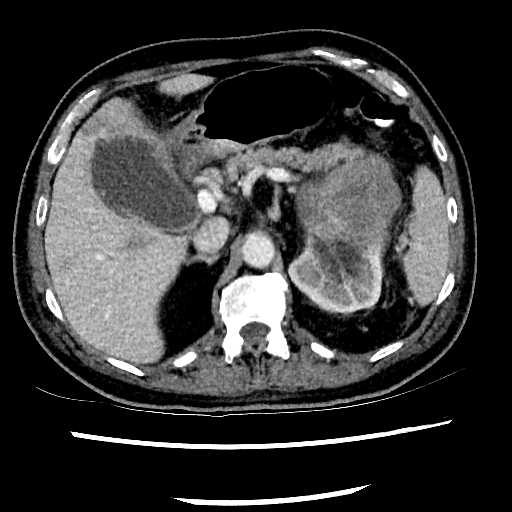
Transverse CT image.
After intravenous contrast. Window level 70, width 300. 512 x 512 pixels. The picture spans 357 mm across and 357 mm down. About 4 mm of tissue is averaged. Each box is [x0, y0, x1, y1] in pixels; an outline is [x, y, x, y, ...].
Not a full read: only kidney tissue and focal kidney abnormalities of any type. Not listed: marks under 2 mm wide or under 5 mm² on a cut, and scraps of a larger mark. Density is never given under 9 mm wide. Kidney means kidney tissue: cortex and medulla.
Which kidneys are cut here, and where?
This cut lies at the very end of the right kidney. Left kidney tissue: outline [309, 228, 316, 233, 327, 238, 338, 241, 351, 242, 364, 251, 375, 253, 383, 248, 384, 249, 383, 260, 381, 262, 381, 266, 383, 268, 383, 280, 381, 282, 381, 295, 379, 303, 375, 305, 373, 308, 363, 309, 352, 314, 329, 313, 320, 308, 293, 283, 288, 269, 291, 263, 304, 251, 308, 238, 307, 232].
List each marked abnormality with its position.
- Focal abnormality of the left kidney, 73 mm, outline [365, 157, 383, 160, 388, 165, 389, 173, 401, 190, 401, 200, 388, 227, 388, 241, 386, 247, 376, 253, 363, 251, 350, 242, 333, 240, 315, 233, 307, 227, 305, 221, 298, 213, 298, 199, 301, 190, 304, 186, 312, 182, 317, 182, 326, 179, 338, 168, 350, 162]; average density 65 HU, above the adjacent parenchyma (40 HU).